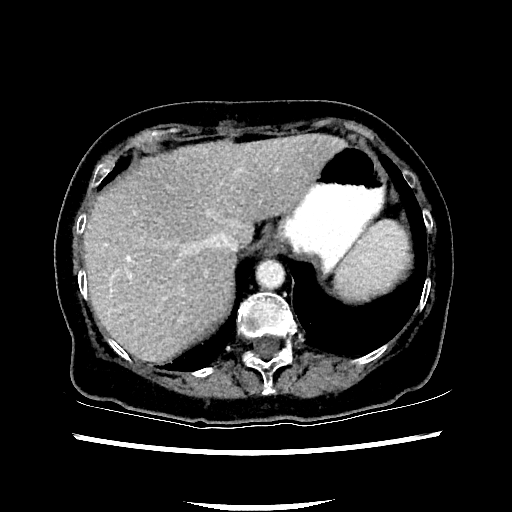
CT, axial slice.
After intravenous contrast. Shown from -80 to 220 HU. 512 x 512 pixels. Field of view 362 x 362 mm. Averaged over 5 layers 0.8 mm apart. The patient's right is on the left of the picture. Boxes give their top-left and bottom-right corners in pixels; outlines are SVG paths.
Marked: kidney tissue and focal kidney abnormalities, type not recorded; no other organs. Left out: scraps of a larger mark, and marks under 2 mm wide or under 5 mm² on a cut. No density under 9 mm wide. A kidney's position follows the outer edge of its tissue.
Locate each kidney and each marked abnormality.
The slice lies above the level of the kidneys, by roughly 3 cm; no kidney tissue is cut.